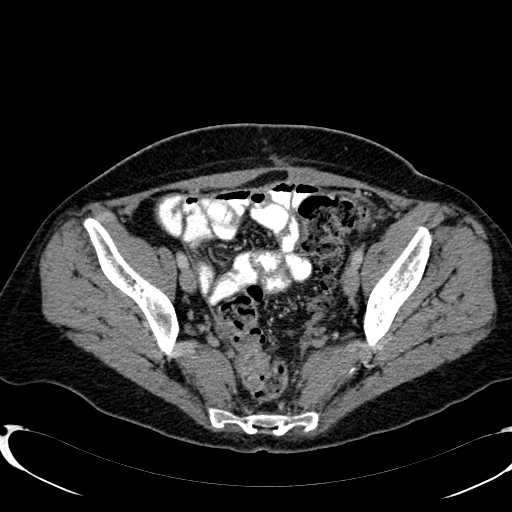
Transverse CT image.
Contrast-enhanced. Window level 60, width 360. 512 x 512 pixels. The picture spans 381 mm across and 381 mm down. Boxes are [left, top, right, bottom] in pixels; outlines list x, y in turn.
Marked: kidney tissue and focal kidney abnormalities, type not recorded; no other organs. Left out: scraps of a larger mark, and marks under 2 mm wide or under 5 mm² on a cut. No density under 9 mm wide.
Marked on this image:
The slice lies below the level of the kidneys, by roughly 10 cm; no kidney tissue is cut.